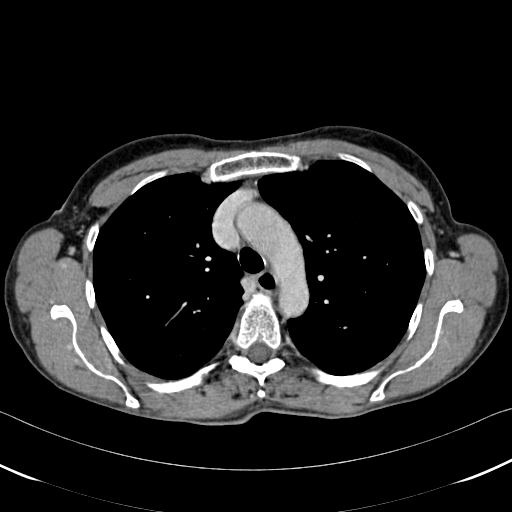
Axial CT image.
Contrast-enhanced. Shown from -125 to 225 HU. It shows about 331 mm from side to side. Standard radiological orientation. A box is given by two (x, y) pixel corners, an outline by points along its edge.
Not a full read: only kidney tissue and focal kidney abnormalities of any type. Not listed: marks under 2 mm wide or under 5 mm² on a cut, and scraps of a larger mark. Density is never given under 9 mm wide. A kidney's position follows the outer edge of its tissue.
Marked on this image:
No kidney is on this slice, which lies roughly 18 cm above the level of the kidneys.